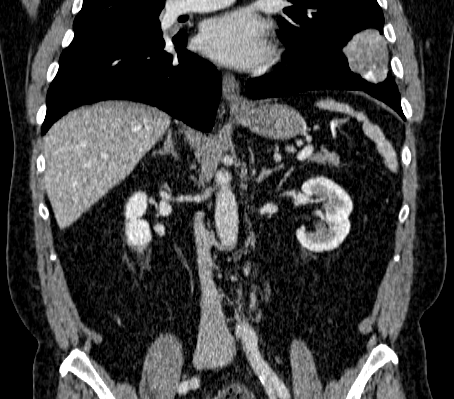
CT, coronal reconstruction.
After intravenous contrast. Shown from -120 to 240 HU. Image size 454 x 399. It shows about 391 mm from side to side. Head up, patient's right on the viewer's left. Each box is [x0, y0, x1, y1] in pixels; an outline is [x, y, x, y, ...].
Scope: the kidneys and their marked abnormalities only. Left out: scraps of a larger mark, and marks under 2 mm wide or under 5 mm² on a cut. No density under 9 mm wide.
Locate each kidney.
Right kidney tissue: [124, 191, 152, 249]. Left kidney [295, 175, 355, 255].
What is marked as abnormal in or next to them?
No focal abnormality is marked in the right kidney on this image.